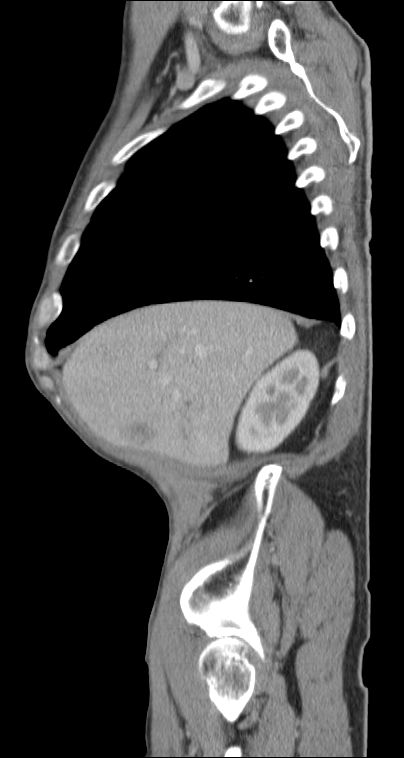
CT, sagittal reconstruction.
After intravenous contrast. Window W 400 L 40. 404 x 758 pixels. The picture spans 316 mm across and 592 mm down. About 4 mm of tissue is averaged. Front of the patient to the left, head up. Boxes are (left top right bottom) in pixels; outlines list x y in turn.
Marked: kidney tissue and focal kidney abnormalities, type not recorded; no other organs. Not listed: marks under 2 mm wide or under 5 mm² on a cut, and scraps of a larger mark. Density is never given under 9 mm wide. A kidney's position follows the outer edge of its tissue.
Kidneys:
Right kidney (234 348 321 456).
The right kidney shows no marked lesion here.